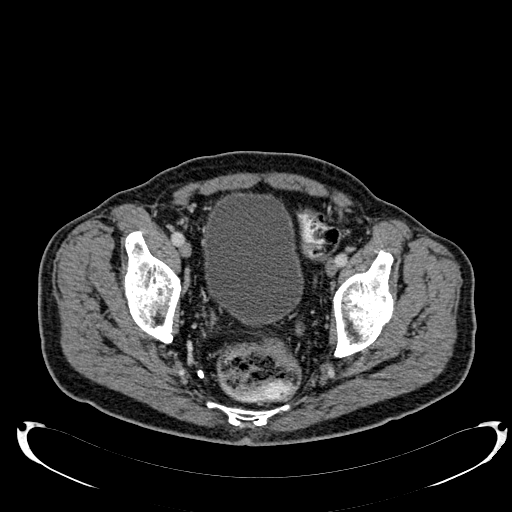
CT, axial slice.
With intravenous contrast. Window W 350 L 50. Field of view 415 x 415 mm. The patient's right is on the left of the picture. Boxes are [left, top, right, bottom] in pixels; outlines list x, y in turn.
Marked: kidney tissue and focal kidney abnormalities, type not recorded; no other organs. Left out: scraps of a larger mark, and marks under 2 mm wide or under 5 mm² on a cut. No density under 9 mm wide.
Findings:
This slice is roughly 13 cm below the level of the kidneys and shows no kidney.